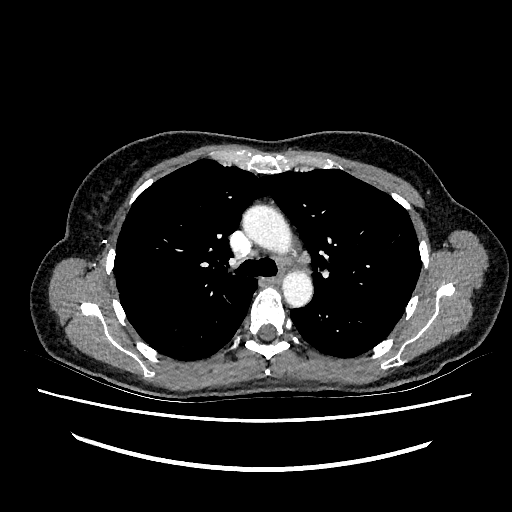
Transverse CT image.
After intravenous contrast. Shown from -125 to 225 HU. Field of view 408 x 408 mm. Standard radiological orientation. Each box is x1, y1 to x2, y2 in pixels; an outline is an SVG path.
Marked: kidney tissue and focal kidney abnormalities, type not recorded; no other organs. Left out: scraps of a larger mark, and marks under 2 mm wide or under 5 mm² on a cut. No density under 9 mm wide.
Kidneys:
This slice is about 17 cm above the level of the kidneys and shows no kidney.